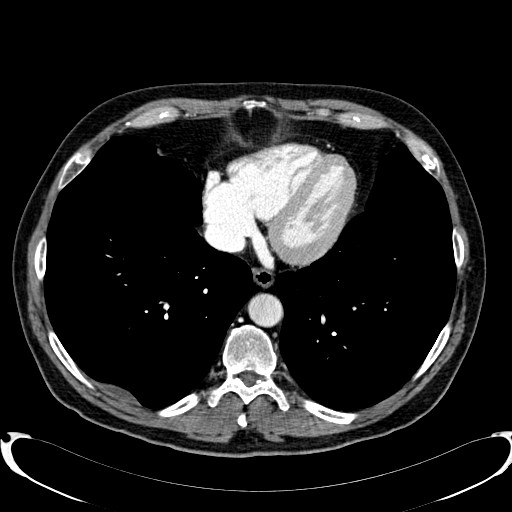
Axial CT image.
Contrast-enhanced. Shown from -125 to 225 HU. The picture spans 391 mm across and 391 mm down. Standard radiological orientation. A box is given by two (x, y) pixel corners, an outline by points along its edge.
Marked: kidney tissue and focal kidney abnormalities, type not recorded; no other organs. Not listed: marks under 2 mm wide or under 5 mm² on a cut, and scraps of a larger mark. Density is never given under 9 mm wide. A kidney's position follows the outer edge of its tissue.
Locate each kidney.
No kidney is on this slice, which lies about 9 cm above the level of the kidney.
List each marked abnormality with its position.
None.